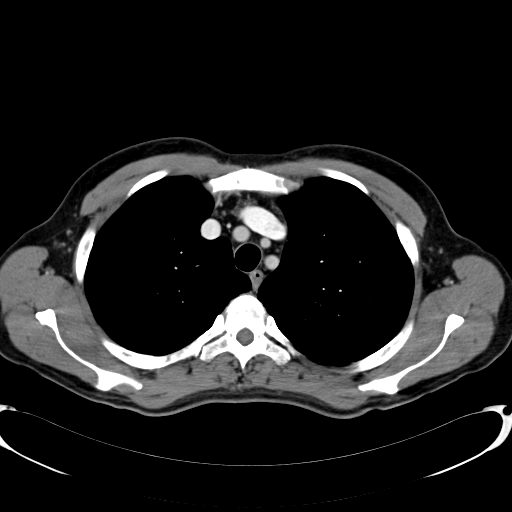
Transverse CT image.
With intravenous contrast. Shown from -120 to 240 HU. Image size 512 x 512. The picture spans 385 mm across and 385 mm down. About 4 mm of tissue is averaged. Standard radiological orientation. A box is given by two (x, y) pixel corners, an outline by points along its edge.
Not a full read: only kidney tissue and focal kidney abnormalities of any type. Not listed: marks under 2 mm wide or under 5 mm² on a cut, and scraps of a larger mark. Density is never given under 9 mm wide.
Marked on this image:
No kidney is on this slice, which lies roughly 25 cm above the level of the kidneys.